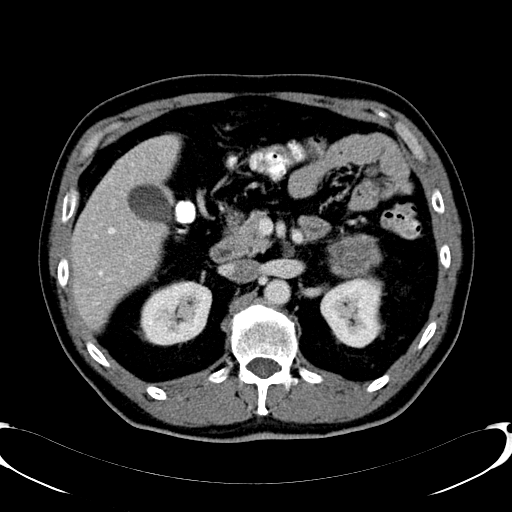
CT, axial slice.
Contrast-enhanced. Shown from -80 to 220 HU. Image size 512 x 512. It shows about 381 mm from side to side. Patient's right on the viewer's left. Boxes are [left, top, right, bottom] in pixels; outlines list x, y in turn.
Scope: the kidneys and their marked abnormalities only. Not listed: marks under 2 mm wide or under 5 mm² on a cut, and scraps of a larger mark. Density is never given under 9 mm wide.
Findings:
Right kidney tissue: outline [181, 282, 194, 282, 195, 284, 202, 285, 210, 290, 212, 302, 210, 313, 208, 314, 207, 318, 207, 323, 204, 326, 202, 332, 199, 335, 193, 337, 192, 339, 182, 341, 181, 343, 174, 343, 170, 346, 157, 345, 146, 337, 145, 330, 142, 327, 142, 316, 144, 315, 145, 306, 156, 293, 160, 292, 161, 290, 170, 288, 172, 285, 180, 284], cut through its upper pole. Left kidney tissue: outline [356, 280, 366, 280, 374, 282, 376, 285, 379, 286, 380, 289, 378, 307, 379, 332, 371, 343, 365, 345, 362, 348, 354, 348, 350, 345, 341, 343, 337, 339, 335, 333, 329, 327, 328, 322, 325, 320, 323, 314, 321, 313, 321, 302, 323, 301, 325, 294, 329, 290, 334, 289, 339, 285, 346, 284, 347, 282], cut through its upper pole.
41 mm lesion of the left kidney, anterior part, outline [355, 233, 369, 235, 376, 239, 376, 245, 381, 256, 380, 264, 376, 267, 371, 267, 368, 272, 362, 276, 351, 278, 337, 276, 332, 272, 329, 265, 329, 257, 327, 252, 328, 244, 340, 237, 348, 237]; mean about 60 HU, darker than the nearby kidney tissue (about 155 HU).
No lesion is recorded in the right kidney on this cut.